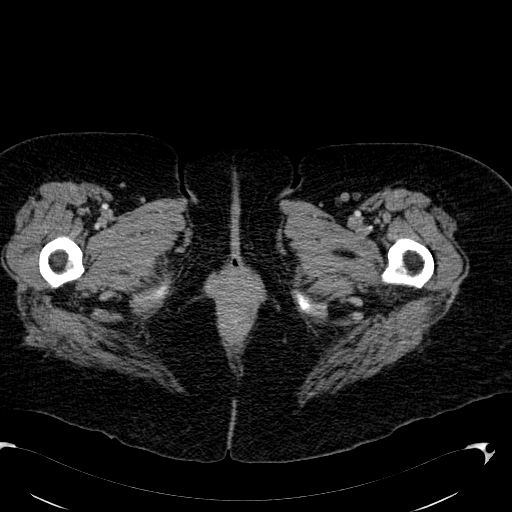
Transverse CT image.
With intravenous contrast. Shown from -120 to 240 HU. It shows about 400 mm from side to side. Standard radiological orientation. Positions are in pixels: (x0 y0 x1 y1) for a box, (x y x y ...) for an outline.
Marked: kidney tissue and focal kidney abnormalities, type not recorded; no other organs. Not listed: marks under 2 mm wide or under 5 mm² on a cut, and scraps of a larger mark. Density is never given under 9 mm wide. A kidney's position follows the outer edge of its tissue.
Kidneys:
The slice lies below the level of the kidneys, by about 25 cm; no kidney tissue is cut.